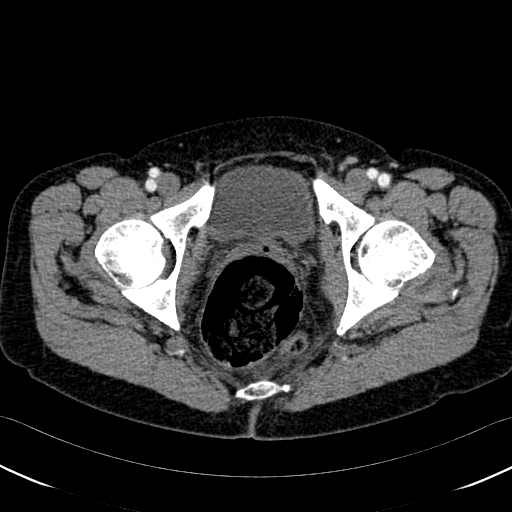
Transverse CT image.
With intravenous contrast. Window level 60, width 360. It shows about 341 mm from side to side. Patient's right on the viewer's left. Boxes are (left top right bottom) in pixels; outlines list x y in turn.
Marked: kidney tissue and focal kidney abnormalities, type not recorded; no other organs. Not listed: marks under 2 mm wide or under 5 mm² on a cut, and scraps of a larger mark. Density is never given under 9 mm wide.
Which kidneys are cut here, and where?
No kidney is on this slice, which lies about 18 cm below the level of the kidneys.
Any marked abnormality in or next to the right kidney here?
No.
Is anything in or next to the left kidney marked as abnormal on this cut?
No.